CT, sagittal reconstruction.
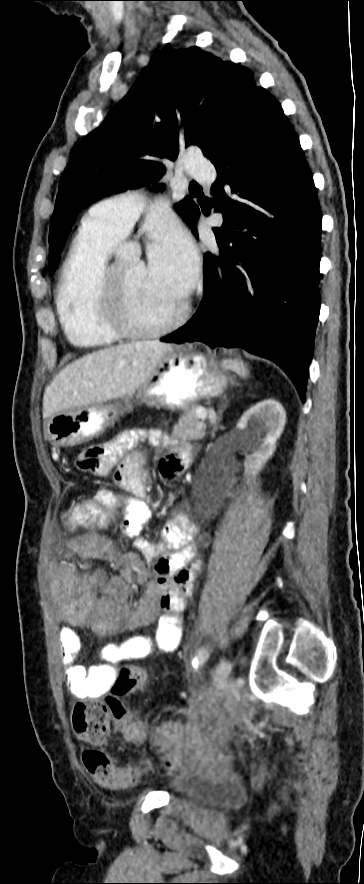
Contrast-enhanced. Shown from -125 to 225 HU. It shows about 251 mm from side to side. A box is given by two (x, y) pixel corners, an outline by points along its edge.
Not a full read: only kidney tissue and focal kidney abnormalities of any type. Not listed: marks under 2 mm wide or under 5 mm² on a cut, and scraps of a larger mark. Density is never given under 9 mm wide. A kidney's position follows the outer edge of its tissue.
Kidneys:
Left kidney (236, 396)-(288, 480).
The left kidney shows no marked abnormality here.